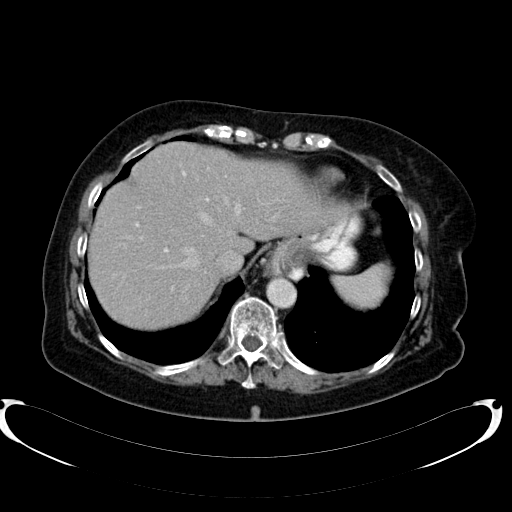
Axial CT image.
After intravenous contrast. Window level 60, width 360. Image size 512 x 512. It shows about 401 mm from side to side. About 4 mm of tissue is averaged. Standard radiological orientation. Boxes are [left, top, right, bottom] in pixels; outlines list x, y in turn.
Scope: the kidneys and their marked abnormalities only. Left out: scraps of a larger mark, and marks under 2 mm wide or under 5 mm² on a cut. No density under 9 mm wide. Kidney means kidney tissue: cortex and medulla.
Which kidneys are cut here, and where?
The slice lies above the level of the kidneys, by about 3 cm; no kidney tissue is cut.
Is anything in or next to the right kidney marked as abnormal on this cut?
No.
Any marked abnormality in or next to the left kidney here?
No.